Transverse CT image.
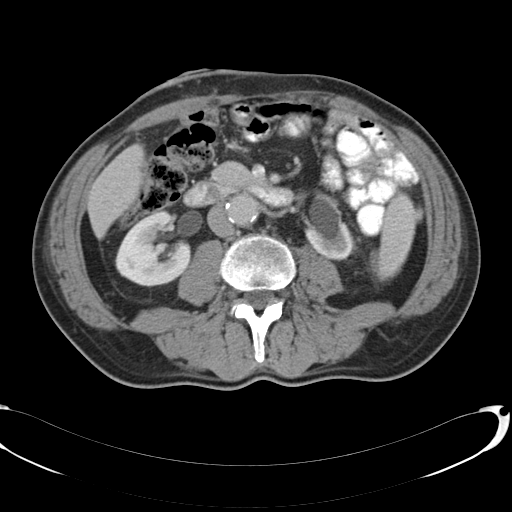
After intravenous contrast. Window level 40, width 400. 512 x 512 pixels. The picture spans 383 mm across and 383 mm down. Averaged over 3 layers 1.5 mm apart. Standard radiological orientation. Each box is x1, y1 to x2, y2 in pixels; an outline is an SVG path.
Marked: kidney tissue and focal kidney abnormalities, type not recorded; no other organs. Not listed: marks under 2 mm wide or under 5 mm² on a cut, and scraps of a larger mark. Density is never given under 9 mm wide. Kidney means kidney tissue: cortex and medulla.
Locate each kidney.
The right renal parenchyma is at x1=114 y1=209 x2=192 y2=288, at the level of its mid portion. Left kidney tissue: x1=303 y1=219 x2=355 y2=261; the slice crosses its upper pole.
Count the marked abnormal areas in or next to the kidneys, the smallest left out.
None.
No focal abnormality is marked in either kidney on this image.